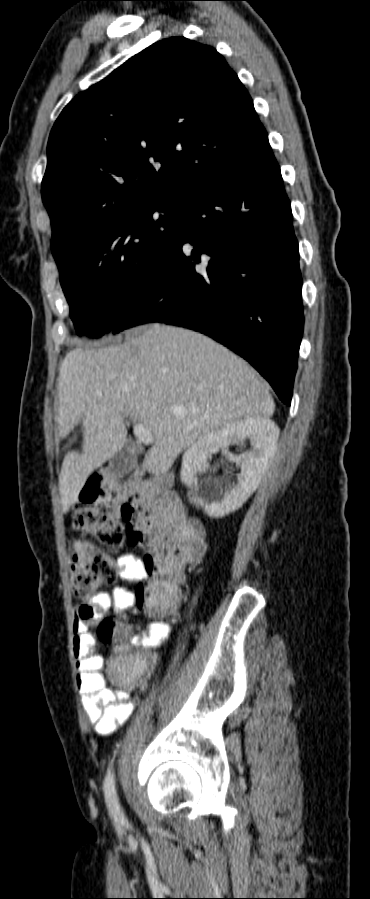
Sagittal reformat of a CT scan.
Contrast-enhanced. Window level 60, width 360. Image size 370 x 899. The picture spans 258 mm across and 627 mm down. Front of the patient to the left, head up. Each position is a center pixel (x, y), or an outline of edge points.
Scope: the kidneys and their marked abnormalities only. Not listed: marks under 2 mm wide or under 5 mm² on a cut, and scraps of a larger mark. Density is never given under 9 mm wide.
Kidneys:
Right kidney tissue: outline (249, 417) (262, 417) (264, 419) (272, 420) (278, 424) (279, 437) (276, 444) (276, 450) (272, 459) (271, 466) (258, 486) (258, 488) (253, 492) (248, 501) (245, 501) (241, 506) (233, 510) (229, 514) (225, 514) (223, 516) (210, 516) (207, 514) (205, 510) (205, 504) (217, 503) (219, 501) (222, 501) (223, 495) (227, 493) (226, 491) (233, 488) (238, 483) (237, 479) (240, 472) (240, 464) (235, 463) (231, 459) (242, 458) (246, 456) (252, 448) (252, 444) (249, 441) (245, 441) (243, 443) (237, 443) (235, 445) (225, 447) (215, 454) (212, 454) (206, 460) (205, 466) (202, 471) (194, 479) (195, 482) (191, 484) (186, 484) (182, 480) (183, 457) (187, 450) (196, 443) (198, 443) (200, 439) (205, 437) (209, 433) (217, 432) (228, 424) (234, 424) (239, 420) (247, 419).
No abnormality is recorded in the right kidney on this cut.